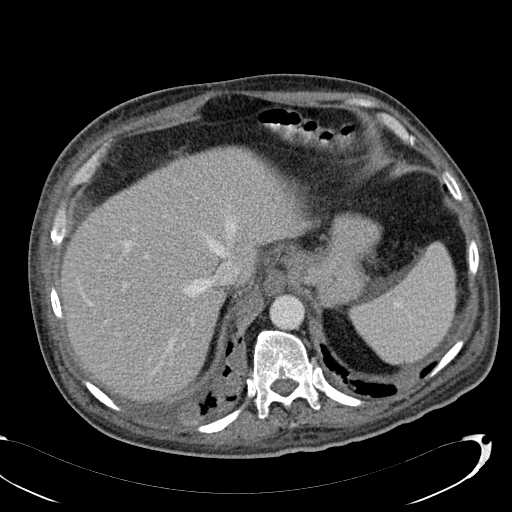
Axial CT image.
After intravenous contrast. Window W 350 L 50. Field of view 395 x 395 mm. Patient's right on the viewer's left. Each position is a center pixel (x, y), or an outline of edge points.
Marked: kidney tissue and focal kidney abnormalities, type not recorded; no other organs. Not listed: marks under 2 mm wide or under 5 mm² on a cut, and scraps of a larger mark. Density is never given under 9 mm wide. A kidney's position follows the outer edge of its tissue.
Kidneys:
No kidney is on this slice, which lies less than 3 cm above the level of the kidneys.